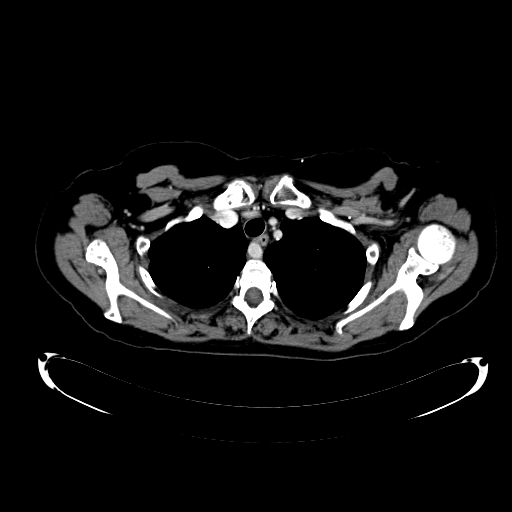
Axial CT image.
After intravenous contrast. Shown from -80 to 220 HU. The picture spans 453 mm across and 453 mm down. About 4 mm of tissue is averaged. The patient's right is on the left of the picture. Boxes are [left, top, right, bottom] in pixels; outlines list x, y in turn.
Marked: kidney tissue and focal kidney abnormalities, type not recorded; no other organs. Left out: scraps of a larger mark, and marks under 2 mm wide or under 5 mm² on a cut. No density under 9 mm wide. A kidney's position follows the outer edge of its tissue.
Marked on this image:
This slice is about 23 cm above the level of the kidneys and shows no kidney.